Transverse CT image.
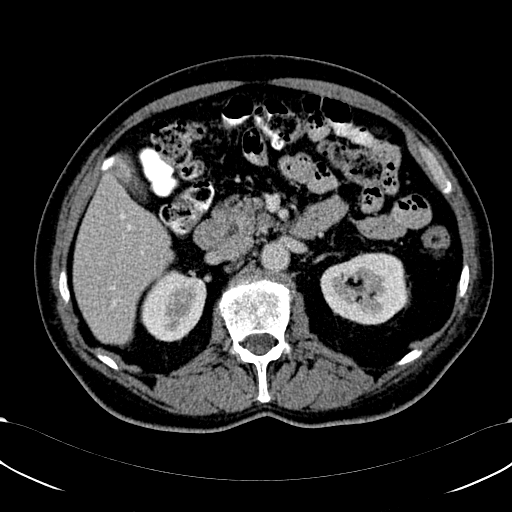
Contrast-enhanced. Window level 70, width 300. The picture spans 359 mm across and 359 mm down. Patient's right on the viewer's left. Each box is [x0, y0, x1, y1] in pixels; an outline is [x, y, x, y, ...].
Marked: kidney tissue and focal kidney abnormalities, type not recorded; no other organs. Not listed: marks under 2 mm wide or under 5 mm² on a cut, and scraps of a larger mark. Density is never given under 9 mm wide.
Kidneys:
Right kidney [141, 270, 209, 343]; the slice crosses its upper pole. The left renal parenchyma is at [319, 252, 410, 326].
No lesion is recorded in either kidney on this cut.